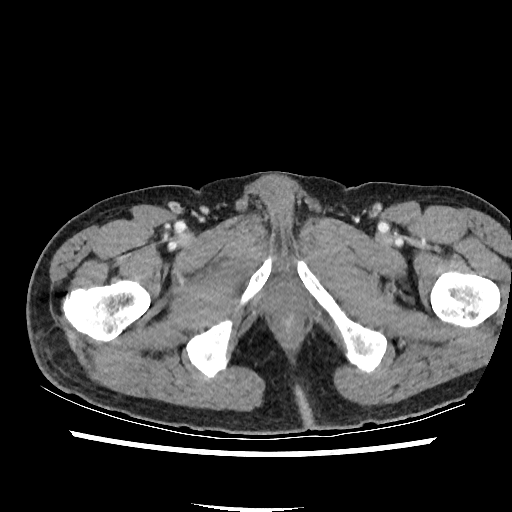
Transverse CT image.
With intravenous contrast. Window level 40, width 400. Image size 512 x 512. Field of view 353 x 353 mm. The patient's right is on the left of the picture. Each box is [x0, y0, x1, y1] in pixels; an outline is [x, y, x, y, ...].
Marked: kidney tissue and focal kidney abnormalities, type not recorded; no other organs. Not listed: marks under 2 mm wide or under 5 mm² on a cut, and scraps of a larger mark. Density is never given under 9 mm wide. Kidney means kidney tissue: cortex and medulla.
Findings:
The slice lies below the level of the kidneys, by about 23 cm; no kidney tissue is cut.